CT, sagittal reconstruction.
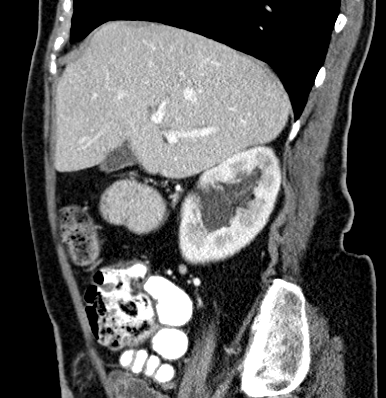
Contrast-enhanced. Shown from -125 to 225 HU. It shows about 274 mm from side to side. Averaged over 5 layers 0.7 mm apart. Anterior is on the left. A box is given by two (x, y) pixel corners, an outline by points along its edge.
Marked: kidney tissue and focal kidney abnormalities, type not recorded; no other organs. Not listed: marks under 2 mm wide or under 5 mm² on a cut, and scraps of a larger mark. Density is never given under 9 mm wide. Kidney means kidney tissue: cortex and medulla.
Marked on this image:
Right kidney tissue: outline (257, 146) (265, 146) (272, 149) (279, 160) (279, 168) (282, 174) (282, 182) (276, 197) (276, 201) (272, 208) (271, 215) (266, 222) (264, 228) (253, 240) (231, 256) (224, 259) (206, 261) (203, 263) (190, 263) (183, 256) (180, 247) (180, 225) (183, 215) (183, 206) (186, 199) (189, 197) (194, 198) (194, 201) (197, 205) (196, 210) (200, 214) (203, 226) (209, 232) (212, 232) (221, 227) (227, 227) (238, 209) (243, 207) (248, 201) (254, 197) (254, 189) (262, 175) (262, 172) (256, 168) (251, 172) (242, 173) (233, 182) (216, 181) (208, 185) (203, 185) (200, 182) (200, 178) (205, 170) (215, 167) (226, 160) (227, 158) (241, 151).
No focal abnormality is marked in the right kidney on this image.